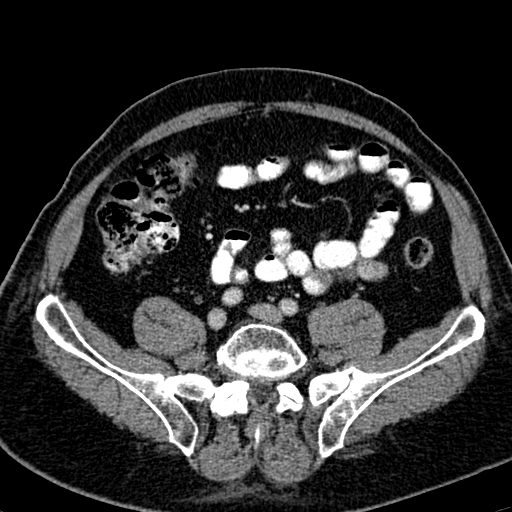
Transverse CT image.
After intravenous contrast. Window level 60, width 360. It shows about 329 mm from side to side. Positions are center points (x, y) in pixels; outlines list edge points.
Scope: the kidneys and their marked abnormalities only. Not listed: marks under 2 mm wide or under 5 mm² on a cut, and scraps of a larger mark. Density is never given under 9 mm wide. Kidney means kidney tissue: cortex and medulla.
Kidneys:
The slice lies below the level of the kidneys, by roughly 4 cm; no kidney tissue is cut.